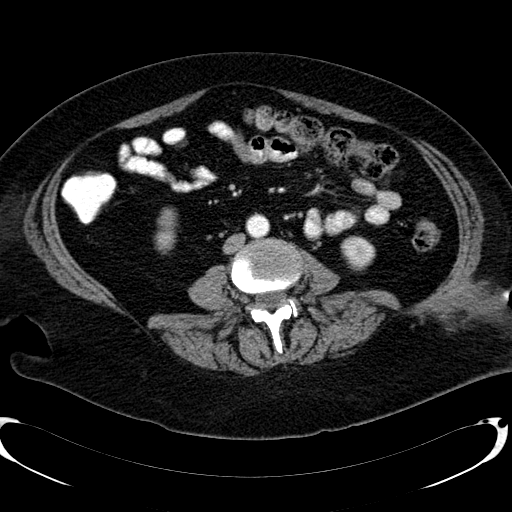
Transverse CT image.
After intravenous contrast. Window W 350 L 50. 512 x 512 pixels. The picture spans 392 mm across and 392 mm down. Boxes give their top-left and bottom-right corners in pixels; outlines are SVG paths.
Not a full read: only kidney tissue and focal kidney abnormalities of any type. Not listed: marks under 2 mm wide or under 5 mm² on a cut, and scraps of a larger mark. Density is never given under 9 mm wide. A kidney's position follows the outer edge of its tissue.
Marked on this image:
Right kidney x1=155 y1=208 x2=178 y2=254. The left renal parenchyma is at x1=340 y1=235 x2=377 y2=270; the slice crosses its lower pole.
No focal lesion is recorded in either kidney on this cut.